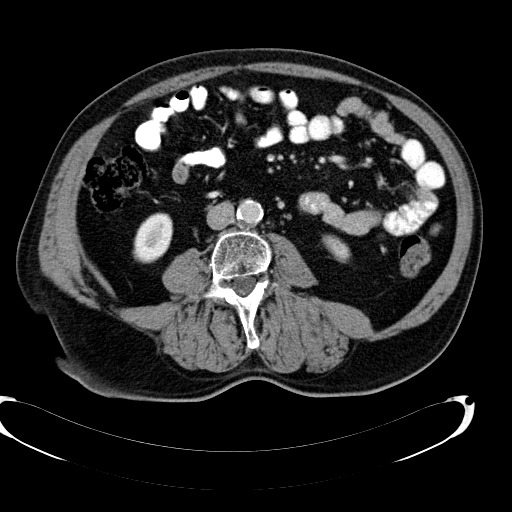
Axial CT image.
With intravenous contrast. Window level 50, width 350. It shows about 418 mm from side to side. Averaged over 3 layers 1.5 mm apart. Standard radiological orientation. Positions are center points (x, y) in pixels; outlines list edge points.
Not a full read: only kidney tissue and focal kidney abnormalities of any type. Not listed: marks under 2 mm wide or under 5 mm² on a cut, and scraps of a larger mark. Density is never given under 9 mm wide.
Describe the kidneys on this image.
Right kidney tissue: outline (157, 213) (167, 214) (171, 219) (171, 222) (173, 223) (173, 236) (171, 237) (168, 249) (162, 256) (152, 262) (142, 262) (138, 260) (135, 255) (135, 240) (138, 229) (149, 217); the slice crosses its lower pole. Left kidney tissue: outline (325, 235) (336, 236) (337, 238) (341, 239) (345, 244) (348, 245) (350, 251) (349, 260) (339, 261) (337, 258) (334, 257) (332, 253) (323, 244) (323, 236); the slice crosses its lower pole.
No focal abnormality is marked in the left kidney on this image.